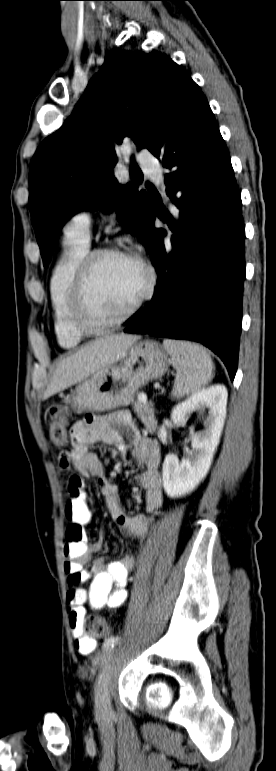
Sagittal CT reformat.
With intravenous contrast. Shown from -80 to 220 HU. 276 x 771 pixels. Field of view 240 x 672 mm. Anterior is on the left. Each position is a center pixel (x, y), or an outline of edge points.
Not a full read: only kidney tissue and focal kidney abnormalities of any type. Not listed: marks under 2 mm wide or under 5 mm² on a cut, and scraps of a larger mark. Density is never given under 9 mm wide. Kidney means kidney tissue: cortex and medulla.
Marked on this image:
Left kidney tissue: outline (213, 384) (223, 384) (228, 391) (228, 396) (227, 406) (225, 410) (226, 417) (223, 430) (220, 436) (220, 442) (216, 449) (213, 462) (207, 475) (195, 489) (180, 498) (172, 498) (165, 493) (162, 485) (162, 467) (164, 464) (165, 455) (169, 453) (175, 453) (180, 463) (183, 456) (189, 455) (186, 453) (189, 453) (191, 451) (192, 449) (190, 444) (192, 442) (192, 435) (196, 432) (200, 432) (205, 429) (205, 419) (209, 415) (209, 411) (206, 409) (203, 412) (193, 412) (187, 420) (186, 425) (175, 425) (174, 421) (170, 418) (170, 415) (172, 414) (173, 408) (183, 399).